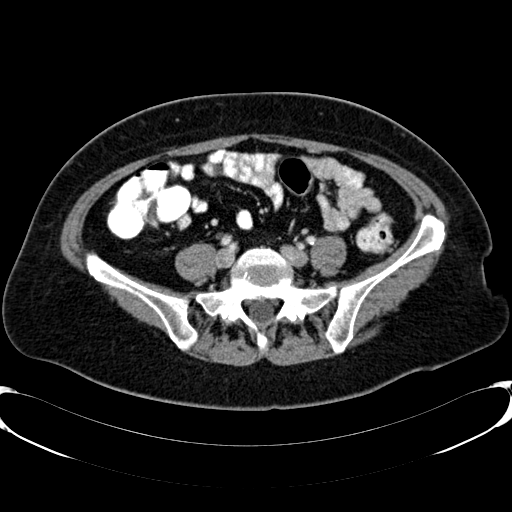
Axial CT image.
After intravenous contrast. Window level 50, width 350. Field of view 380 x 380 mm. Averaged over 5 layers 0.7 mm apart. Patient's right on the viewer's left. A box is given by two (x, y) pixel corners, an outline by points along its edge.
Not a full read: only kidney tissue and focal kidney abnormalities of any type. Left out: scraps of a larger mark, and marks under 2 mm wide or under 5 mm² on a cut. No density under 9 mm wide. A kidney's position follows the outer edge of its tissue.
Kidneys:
This slice is roughly 3 cm below the level of the kidney and shows no kidney.